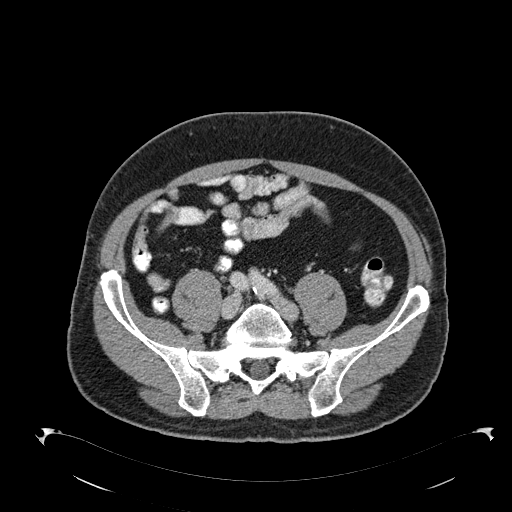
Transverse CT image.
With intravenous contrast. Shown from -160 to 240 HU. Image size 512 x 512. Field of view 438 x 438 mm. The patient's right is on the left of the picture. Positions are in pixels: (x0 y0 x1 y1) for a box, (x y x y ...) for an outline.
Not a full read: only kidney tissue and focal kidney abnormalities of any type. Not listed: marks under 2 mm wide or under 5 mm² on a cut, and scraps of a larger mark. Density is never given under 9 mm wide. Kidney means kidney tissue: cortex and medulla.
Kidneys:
This slice is about 5 cm below the level of the kidneys and shows no kidney.